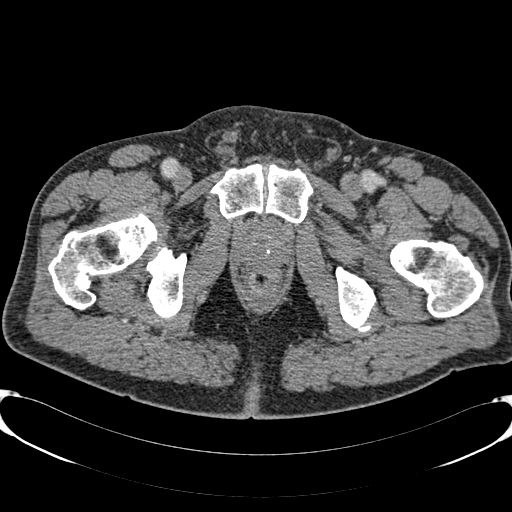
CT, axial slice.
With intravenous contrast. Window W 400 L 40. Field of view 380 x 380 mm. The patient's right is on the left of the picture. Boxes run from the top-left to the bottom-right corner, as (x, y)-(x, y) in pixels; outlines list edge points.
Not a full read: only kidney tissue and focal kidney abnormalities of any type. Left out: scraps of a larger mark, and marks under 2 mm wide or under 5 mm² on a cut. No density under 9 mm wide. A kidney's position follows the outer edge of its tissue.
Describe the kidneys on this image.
The slice lies below the level of the kidneys, by about 19 cm; no kidney tissue is cut.